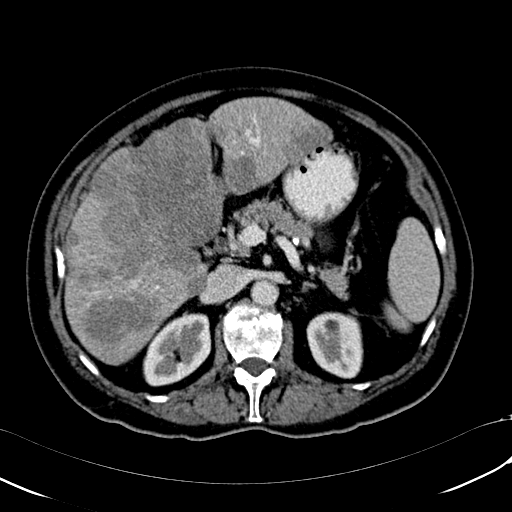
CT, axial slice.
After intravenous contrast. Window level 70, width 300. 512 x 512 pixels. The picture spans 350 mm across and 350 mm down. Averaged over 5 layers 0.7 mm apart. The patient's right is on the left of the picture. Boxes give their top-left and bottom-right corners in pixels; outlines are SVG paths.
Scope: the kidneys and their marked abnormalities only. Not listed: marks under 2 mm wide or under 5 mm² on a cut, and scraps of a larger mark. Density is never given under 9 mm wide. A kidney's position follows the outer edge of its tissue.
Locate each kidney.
Right kidney x1=141 y1=311 x2=214 y2=389, cut through its upper pole. Left kidney tissue: x1=305 y1=310 x2=366 y2=381, at the level of its upper pole.
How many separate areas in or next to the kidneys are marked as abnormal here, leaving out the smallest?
None.
No abnormality is recorded in either kidney on this cut.